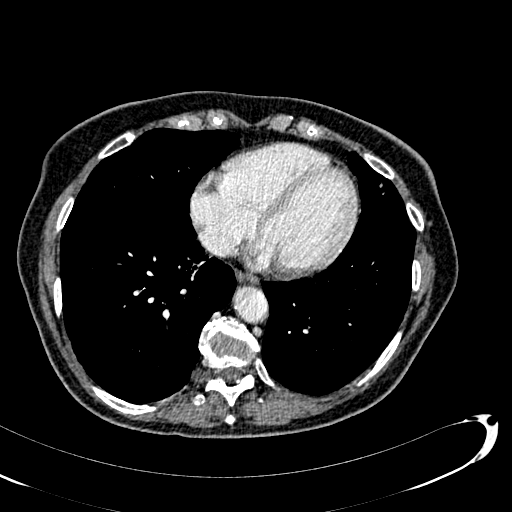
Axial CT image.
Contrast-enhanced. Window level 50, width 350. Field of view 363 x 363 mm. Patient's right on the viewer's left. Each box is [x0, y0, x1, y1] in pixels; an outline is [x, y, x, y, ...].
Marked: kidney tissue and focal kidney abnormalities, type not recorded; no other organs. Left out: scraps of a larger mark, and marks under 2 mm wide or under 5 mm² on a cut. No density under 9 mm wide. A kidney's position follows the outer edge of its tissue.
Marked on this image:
No kidney is on this slice, which lies roughly 8 cm above the level of the kidneys.